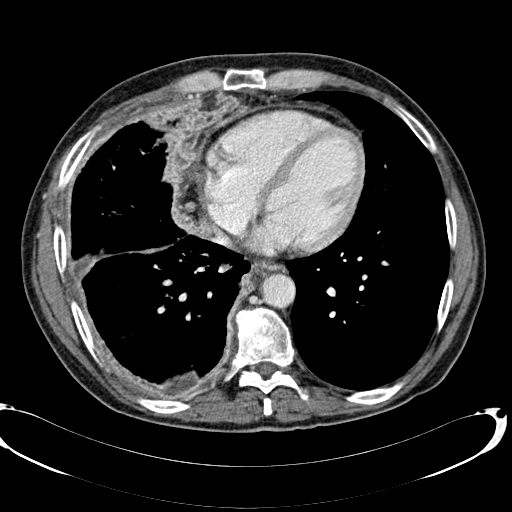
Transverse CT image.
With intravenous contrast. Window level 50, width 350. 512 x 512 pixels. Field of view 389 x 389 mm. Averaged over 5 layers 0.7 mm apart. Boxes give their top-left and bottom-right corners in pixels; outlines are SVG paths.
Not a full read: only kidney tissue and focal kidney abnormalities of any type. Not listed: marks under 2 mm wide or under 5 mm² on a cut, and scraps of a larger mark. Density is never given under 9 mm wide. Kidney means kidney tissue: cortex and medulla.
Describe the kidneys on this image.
This slice is roughly 9 cm above the level of the kidney and shows no kidney.